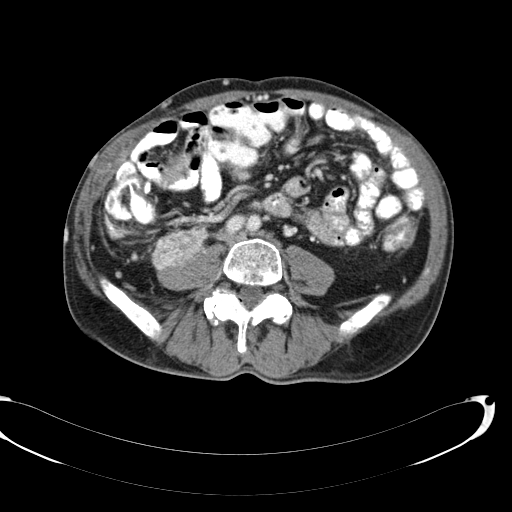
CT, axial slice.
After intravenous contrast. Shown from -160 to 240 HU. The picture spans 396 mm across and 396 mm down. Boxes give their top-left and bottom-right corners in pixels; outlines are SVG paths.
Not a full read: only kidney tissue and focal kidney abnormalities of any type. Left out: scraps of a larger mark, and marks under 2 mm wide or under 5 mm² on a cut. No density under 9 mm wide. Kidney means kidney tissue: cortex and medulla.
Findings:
The slice lies below the level of the kidney, by less than 3 cm; no kidney tissue is cut.